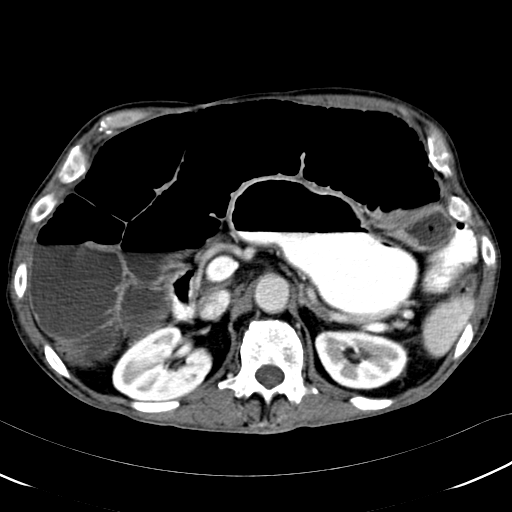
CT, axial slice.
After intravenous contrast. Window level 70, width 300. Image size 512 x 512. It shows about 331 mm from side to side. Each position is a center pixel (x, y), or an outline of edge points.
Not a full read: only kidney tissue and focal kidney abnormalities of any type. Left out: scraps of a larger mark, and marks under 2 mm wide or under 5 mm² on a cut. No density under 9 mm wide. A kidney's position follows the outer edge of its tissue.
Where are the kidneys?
Right kidney tissue: outline (165, 327) (177, 328) (181, 333) (181, 338) (171, 352) (170, 356) (166, 356) (163, 359) (160, 359) (155, 364) (155, 365) (166, 370) (174, 372) (178, 371) (183, 369) (187, 365) (187, 358) (191, 352) (204, 349) (210, 357) (211, 366) (203, 382) (196, 389) (185, 394) (184, 396) (179, 396) (174, 399) (168, 400) (135, 399) (131, 395) (128, 395) (119, 390) (115, 386) (113, 379) (115, 367) (117, 364) (132, 346) (139, 341) (159, 332); the slice crosses its interpolar region. Left kidney tissue: outline (334, 332) (339, 334) (342, 334) (344, 332) (358, 332) (363, 334) (375, 335) (386, 341) (394, 343) (403, 350) (405, 355) (405, 363) (402, 370) (390, 382) (387, 382) (373, 389) (351, 388) (339, 383) (332, 377) (324, 367) (321, 360) (318, 357) (317, 349) (315, 348) (316, 338) (318, 340) (322, 333).
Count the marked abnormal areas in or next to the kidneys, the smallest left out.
None.
No focal abnormality is marked in either kidney on this image.